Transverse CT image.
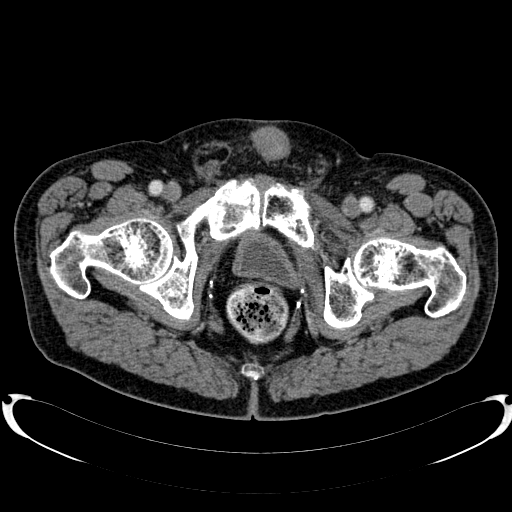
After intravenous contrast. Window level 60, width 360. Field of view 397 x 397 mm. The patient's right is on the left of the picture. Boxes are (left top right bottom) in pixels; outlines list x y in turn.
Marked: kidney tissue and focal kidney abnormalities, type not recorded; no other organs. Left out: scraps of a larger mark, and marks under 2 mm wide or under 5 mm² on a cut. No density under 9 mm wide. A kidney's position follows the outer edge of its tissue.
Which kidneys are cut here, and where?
No kidney is on this slice, which lies roughly 18 cm below the level of the kidneys.
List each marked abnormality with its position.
None.